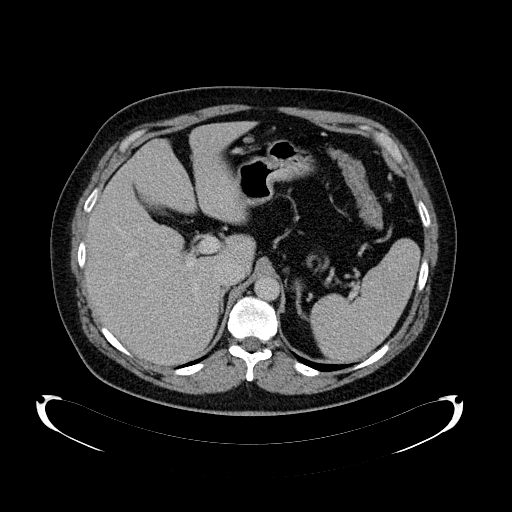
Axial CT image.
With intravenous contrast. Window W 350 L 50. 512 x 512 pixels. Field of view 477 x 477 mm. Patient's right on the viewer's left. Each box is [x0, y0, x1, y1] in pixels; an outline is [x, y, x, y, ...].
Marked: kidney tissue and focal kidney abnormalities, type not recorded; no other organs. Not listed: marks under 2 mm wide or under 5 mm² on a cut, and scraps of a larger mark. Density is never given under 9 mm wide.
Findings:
The slice lies above the level of the kidneys, by less than 3 cm; no kidney tissue is cut.